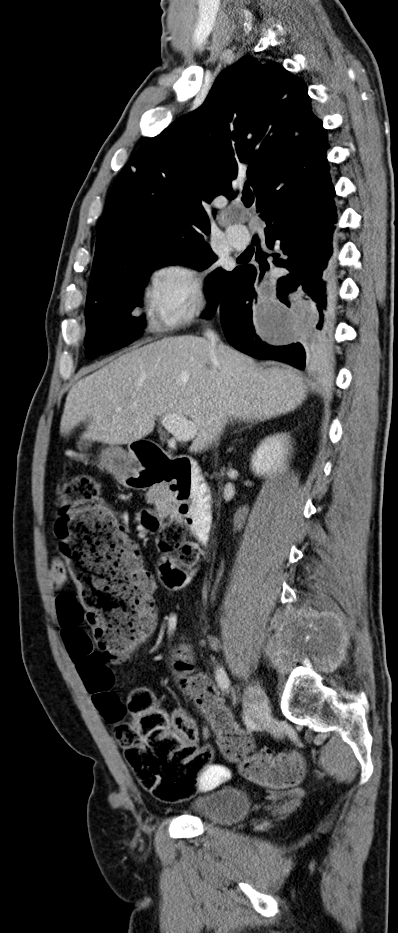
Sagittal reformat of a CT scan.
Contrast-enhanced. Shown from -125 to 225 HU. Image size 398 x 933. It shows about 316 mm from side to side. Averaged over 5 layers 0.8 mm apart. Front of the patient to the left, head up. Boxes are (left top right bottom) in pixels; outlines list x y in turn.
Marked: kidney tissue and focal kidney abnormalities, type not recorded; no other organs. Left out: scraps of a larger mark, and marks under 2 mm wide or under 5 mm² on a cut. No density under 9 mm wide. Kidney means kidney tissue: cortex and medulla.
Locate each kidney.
Right kidney tissue: (249 432 293 479).
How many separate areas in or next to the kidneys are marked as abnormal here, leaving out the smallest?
None.
The right kidney shows no marked focal lesion here.